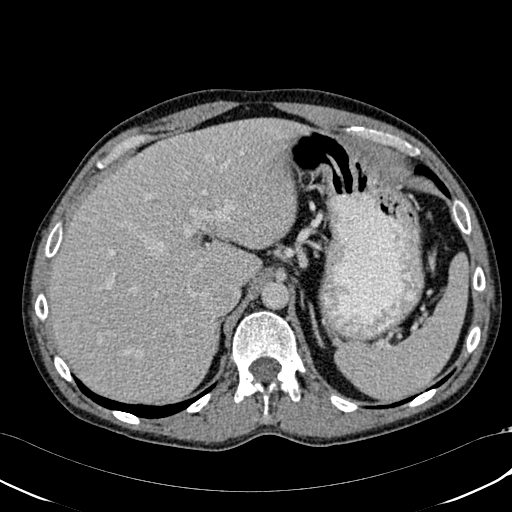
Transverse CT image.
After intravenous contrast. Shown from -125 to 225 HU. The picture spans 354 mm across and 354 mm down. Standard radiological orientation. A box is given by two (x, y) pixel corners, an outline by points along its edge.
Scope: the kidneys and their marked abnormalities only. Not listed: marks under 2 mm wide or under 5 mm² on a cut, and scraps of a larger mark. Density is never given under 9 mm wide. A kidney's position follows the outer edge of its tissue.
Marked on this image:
No kidney is on this slice, which lies less than 3 cm above the level of the kidneys.